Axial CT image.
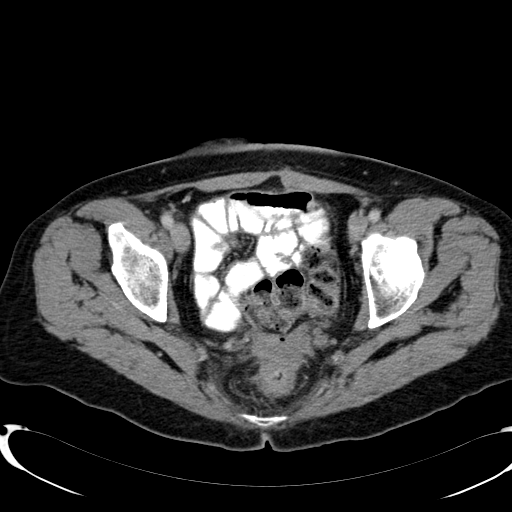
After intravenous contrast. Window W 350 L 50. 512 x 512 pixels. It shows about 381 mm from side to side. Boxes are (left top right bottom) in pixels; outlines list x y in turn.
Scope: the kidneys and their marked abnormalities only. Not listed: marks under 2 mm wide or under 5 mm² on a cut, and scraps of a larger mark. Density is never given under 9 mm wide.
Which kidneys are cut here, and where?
The slice lies below the level of the kidneys, by about 13 cm; no kidney tissue is cut.
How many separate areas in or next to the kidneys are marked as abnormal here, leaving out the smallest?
None.